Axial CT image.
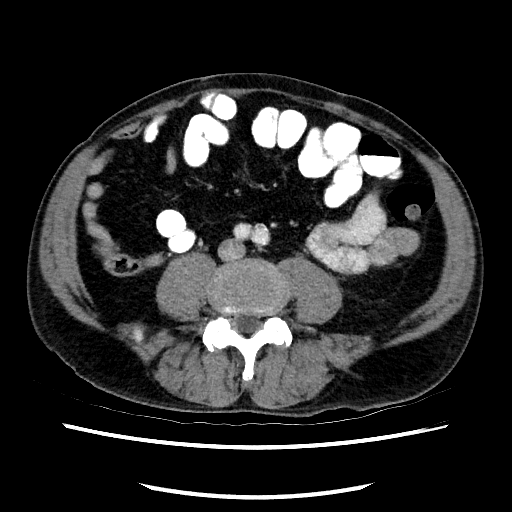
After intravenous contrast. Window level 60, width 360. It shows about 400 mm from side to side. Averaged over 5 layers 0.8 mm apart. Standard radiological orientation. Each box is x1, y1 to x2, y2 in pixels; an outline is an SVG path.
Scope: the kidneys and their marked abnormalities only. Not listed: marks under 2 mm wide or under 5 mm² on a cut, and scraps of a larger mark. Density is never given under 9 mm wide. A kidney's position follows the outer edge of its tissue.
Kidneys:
This slice is about 3 cm below the level of the kidneys and shows no kidney.